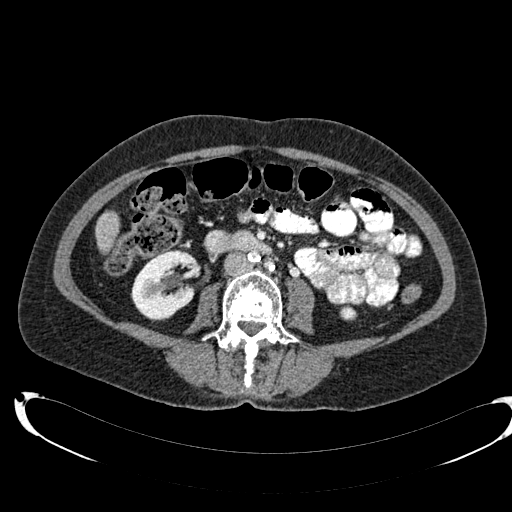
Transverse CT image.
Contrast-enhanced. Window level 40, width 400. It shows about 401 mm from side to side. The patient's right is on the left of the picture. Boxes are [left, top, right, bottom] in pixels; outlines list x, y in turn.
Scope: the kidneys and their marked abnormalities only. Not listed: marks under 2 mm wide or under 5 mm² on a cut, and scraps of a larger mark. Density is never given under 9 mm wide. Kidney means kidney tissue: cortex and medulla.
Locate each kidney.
Right kidney tissue: [130, 249, 199, 320]. The left renal parenchyma is at [340, 307, 358, 321].
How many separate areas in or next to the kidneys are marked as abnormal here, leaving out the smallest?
None.
No focal abnormality is marked in either kidney on this image.